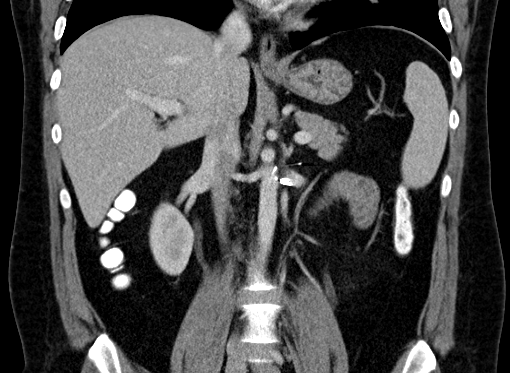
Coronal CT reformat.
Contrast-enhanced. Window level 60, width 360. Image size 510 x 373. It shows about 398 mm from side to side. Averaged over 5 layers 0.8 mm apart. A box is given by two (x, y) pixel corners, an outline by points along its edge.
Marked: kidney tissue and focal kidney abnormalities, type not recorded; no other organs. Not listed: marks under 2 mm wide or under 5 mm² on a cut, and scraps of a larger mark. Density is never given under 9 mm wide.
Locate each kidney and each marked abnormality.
Right kidney tissue: (148, 201)-(196, 278). No left kidney on this image.
No focal abnormality is recorded in the right kidney on this cut.